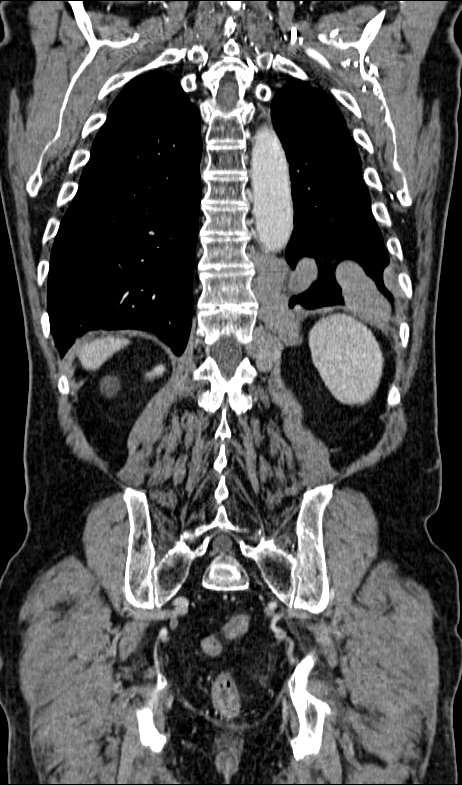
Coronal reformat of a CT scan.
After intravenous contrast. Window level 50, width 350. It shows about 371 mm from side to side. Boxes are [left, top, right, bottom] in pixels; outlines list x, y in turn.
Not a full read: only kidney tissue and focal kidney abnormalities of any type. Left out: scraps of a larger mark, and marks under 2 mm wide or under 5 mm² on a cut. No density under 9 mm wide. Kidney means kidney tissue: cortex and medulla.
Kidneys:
Right kidney tissue: [144, 364, 165, 380]. No left kidney on this image.
The right kidney has an abnormality of 17 by 16 mm, at [100, 375, 119, 397]; mean about 5 HU, near water density.